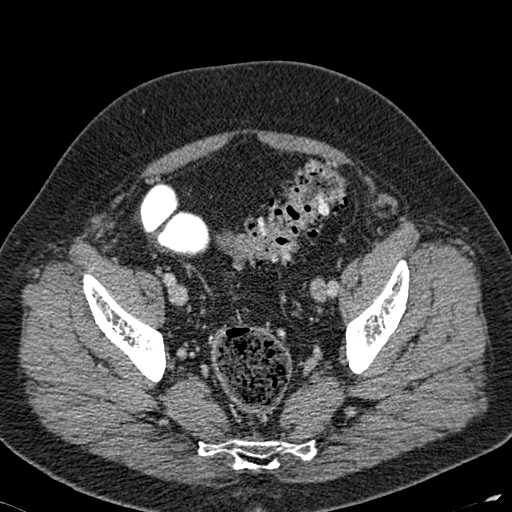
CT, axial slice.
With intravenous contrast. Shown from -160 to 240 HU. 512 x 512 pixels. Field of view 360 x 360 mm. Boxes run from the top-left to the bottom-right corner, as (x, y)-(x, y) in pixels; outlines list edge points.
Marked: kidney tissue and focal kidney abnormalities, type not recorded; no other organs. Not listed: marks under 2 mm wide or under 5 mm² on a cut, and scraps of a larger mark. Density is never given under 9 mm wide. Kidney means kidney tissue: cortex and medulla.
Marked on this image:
No kidney is on this slice, which lies about 13 cm below the level of the kidneys.